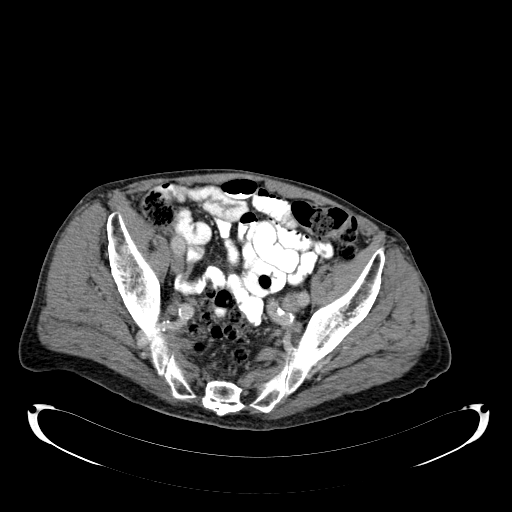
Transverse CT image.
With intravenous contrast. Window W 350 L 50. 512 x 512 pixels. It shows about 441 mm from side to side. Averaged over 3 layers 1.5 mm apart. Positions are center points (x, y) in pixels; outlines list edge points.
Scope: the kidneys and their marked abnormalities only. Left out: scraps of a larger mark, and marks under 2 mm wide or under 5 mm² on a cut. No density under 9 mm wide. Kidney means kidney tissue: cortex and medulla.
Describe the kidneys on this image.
The slice lies below the level of the kidneys, by roughly 7 cm; no kidney tissue is cut.